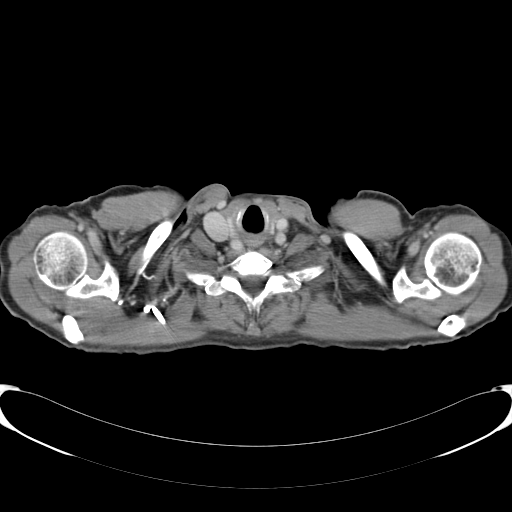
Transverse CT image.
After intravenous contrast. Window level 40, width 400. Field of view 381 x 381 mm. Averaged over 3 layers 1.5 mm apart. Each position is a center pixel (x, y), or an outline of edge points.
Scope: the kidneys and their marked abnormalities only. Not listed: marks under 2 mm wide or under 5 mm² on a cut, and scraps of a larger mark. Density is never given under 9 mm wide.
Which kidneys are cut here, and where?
No kidney is on this slice, which lies about 25 cm above the level of the kidneys.
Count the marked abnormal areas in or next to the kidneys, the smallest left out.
None.